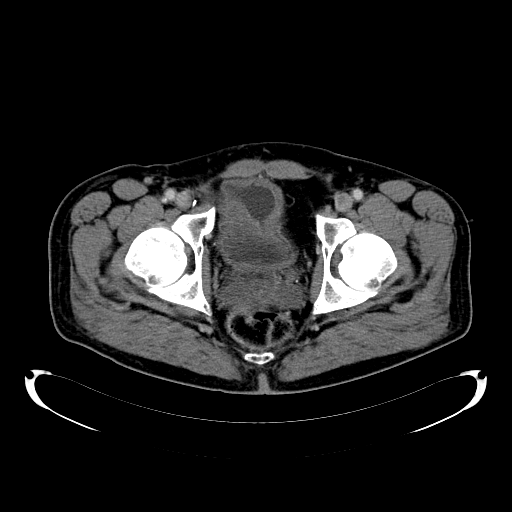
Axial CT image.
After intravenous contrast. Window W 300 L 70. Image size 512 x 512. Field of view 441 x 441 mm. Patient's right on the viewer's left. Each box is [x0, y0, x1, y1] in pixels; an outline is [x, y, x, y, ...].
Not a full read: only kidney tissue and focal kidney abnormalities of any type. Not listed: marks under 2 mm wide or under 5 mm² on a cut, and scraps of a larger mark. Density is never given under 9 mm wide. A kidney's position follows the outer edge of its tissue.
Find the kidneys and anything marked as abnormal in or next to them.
The slice lies below the level of the kidneys, by roughly 15 cm; no kidney tissue is cut.